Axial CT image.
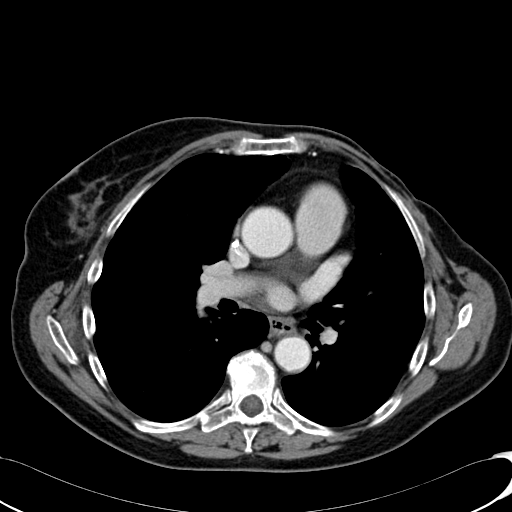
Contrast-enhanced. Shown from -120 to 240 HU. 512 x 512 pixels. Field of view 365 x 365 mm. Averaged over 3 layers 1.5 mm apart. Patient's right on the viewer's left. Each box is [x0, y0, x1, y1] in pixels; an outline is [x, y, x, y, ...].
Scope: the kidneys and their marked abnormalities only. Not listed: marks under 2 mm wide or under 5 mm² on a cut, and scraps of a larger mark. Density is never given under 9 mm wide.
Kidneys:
This slice is roughly 11 cm above the level of the kidneys and shows no kidney.